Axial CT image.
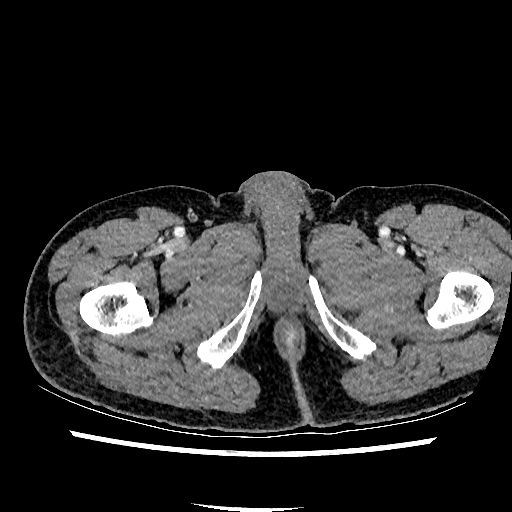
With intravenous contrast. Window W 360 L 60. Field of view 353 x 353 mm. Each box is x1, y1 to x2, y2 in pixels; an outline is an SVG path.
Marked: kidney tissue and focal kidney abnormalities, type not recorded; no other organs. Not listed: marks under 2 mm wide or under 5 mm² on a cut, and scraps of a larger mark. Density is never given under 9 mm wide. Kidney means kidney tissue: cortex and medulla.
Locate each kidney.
No kidney is on this slice, which lies roughly 24 cm below the level of the kidneys.
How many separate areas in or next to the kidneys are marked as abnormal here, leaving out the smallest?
None.